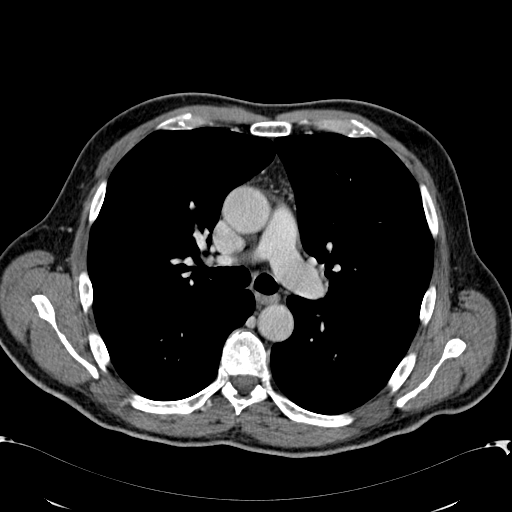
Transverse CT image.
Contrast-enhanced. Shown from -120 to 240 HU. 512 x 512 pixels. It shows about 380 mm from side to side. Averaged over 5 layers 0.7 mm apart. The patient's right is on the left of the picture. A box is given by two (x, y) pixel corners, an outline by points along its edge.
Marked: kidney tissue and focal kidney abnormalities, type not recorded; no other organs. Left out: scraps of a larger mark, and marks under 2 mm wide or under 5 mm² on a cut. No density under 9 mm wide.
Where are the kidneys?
The slice lies above the level of the kidneys, by roughly 14 cm; no kidney tissue is cut.
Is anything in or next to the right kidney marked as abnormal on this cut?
No.
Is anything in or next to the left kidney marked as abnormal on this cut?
No.